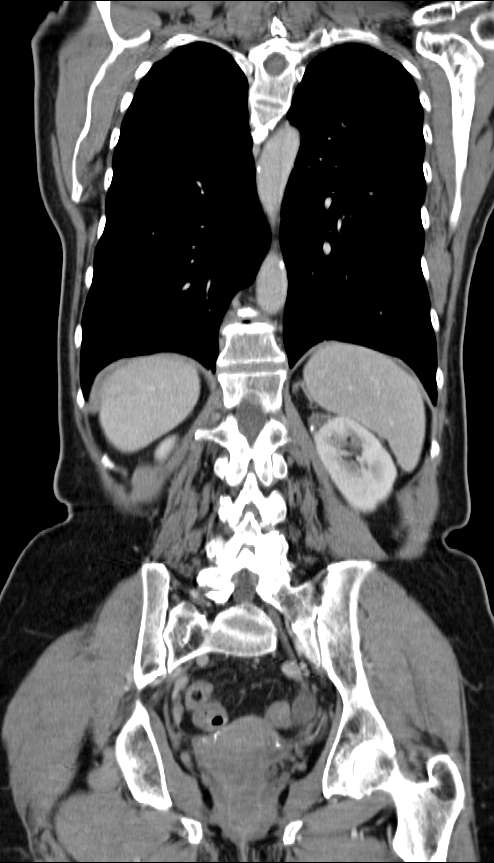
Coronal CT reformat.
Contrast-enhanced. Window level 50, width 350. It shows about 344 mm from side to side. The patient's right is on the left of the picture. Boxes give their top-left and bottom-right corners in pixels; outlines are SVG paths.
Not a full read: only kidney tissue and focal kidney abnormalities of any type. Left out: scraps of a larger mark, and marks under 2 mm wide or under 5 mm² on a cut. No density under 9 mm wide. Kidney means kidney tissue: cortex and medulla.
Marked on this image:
Right kidney tissue: x1=154 y1=435 x2=177 y2=460. Left kidney x1=312 y1=415 x2=398 y2=514.
No lesion is recorded in either kidney on this cut.